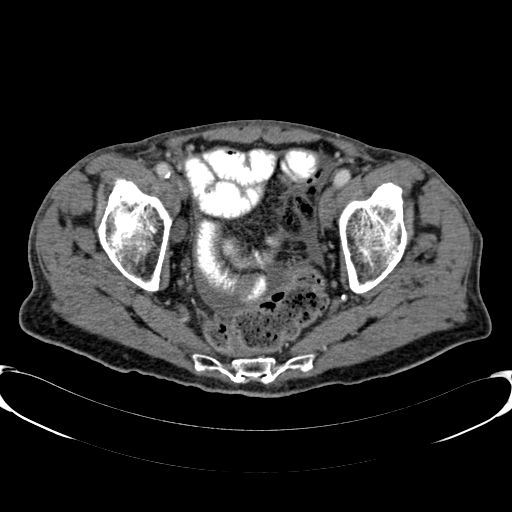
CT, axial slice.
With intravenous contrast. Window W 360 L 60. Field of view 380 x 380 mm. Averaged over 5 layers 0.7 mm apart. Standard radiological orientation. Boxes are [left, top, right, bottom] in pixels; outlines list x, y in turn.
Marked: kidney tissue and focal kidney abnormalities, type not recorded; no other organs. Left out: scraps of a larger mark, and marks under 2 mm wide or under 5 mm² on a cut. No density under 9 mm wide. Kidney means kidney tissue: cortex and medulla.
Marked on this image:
This slice is roughly 16 cm below the level of the kidneys and shows no kidney.